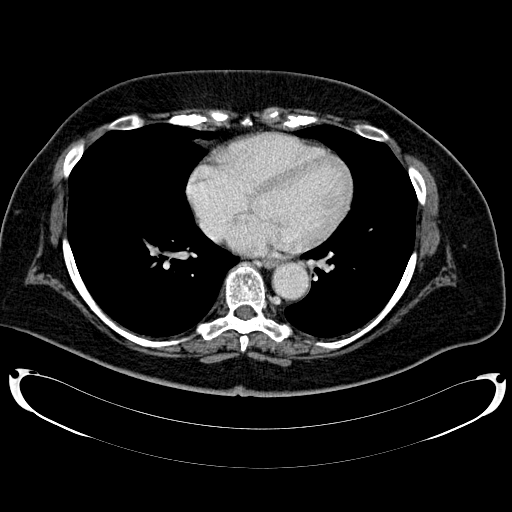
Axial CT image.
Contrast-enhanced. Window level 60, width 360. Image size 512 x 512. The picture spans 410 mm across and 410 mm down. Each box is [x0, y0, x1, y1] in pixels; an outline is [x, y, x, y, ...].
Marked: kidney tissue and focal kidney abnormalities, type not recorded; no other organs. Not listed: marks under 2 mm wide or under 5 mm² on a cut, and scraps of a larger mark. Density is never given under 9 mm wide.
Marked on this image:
This slice is about 14 cm above the level of the kidney and shows no kidney.